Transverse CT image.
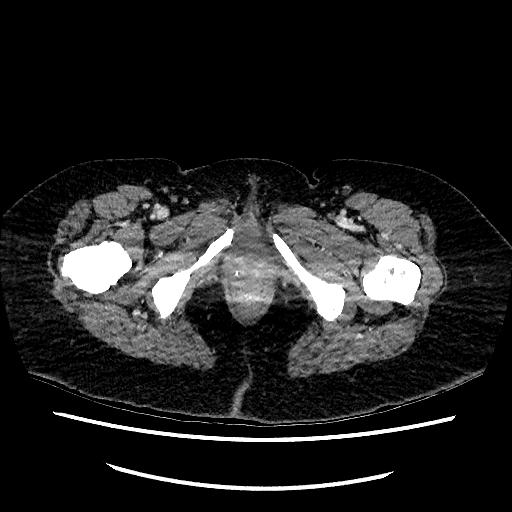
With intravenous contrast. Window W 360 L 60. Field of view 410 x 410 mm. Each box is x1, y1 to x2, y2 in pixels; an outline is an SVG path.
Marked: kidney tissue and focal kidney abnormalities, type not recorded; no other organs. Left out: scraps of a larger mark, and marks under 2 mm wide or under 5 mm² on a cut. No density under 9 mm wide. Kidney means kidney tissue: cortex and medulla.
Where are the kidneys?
No kidney is on this slice, which lies roughly 18 cm below the level of the kidneys.
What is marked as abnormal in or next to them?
None.